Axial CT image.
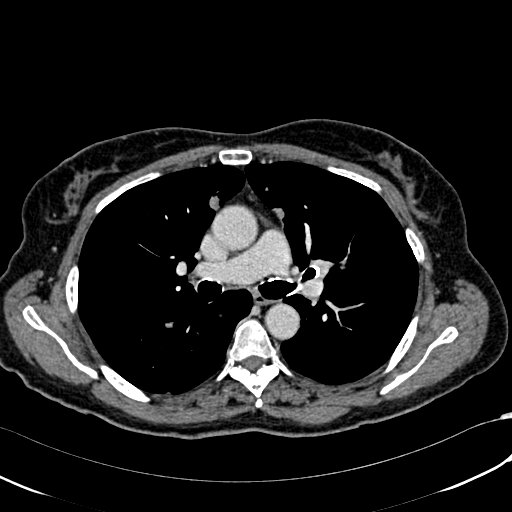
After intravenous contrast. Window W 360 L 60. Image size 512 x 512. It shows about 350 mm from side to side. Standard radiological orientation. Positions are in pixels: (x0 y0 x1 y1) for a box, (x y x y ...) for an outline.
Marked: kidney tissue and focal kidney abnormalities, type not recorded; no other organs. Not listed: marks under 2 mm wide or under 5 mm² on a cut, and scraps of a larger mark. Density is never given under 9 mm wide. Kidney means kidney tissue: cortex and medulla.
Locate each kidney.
This slice is about 16 cm above the level of the kidneys and shows no kidney.
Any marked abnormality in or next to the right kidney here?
No.
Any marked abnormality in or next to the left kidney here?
No.